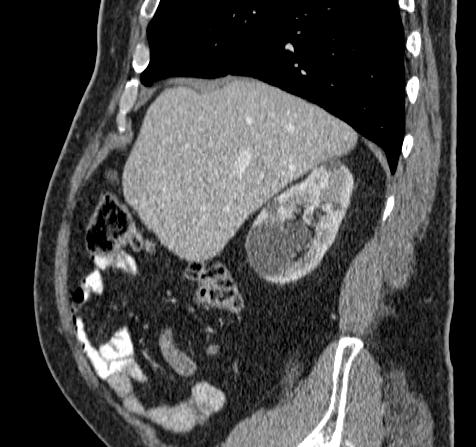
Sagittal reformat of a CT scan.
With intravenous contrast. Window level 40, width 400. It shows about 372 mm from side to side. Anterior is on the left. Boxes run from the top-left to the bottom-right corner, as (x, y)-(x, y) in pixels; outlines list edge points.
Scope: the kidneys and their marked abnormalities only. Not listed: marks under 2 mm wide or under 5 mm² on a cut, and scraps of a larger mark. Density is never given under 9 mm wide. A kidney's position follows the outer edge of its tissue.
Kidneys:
Right kidney tissue: outline (320, 166) (323, 166) (327, 171) (336, 174) (340, 178) (344, 178) (346, 176) (346, 167) (349, 168) (350, 174) (353, 179) (353, 186) (351, 200) (345, 212) (342, 224) (336, 234) (332, 246) (319, 265) (307, 275) (289, 284) (275, 284) (261, 277) (259, 273) (266, 276) (273, 276) (282, 268) (290, 265) (293, 259) (299, 259) (303, 256) (303, 254) (309, 250) (309, 244) (312, 241) (317, 223) (322, 212) (322, 208) (319, 206) (311, 213) (307, 213) (301, 207) (296, 211) (291, 219) (282, 227) (272, 225) (270, 223) (268, 223) (266, 225) (253, 225) (263, 209) (270, 215) (275, 213) (281, 205) (277, 198) (283, 192) (285, 192) (295, 184) (302, 182) (312, 171).
The right kidney has a focal lesion of 54 x 43 mm, anterior lower third, outline (266, 223) (272, 223) (278, 226) (282, 226) (284, 223) (305, 223) (309, 230) (307, 242) (299, 248) (297, 252) (294, 253) (292, 265) (285, 267) (272, 277) (262, 275) (250, 265) (246, 250) (246, 240) (250, 227); mean about 10 HU, darker than the nearby kidney tissue (about 80 HU). The right kidney has a focal lesion of 14 x 12 mm, anterior middle third, at (262, 197)-(282, 216); average density 25 HU, darker than the nearby kidney tissue (about 100 HU). The right kidney has a focal lesion of 21 x 14 mm, upper third, at (322, 156)-(348, 180); about 35 HU inside, hypodense to the adjacent parenchyma (105 HU). Focal lesion of the right kidney, at (330, 203)-(342, 212); seen only at its margin on this cut.